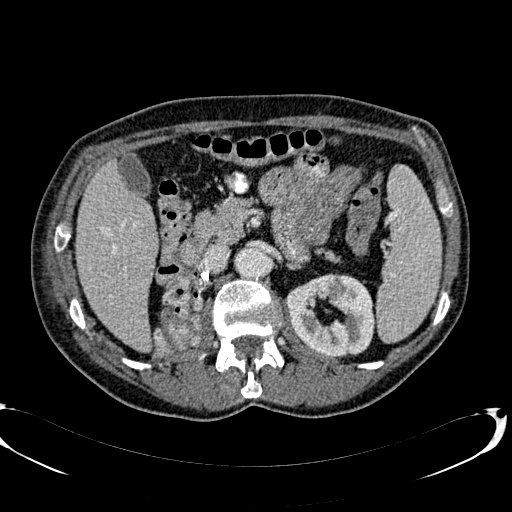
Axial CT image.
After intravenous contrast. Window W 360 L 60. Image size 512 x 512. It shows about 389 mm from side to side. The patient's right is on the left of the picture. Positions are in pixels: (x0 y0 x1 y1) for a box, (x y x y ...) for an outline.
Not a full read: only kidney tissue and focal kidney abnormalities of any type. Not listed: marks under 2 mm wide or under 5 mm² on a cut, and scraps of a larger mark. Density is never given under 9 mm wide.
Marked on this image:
The right renal fossa holds no kidney. Left kidney (285 272 376 359).
- Focal lesion of the left kidney, at (333 276 341 284); under 5 mm on this cut.